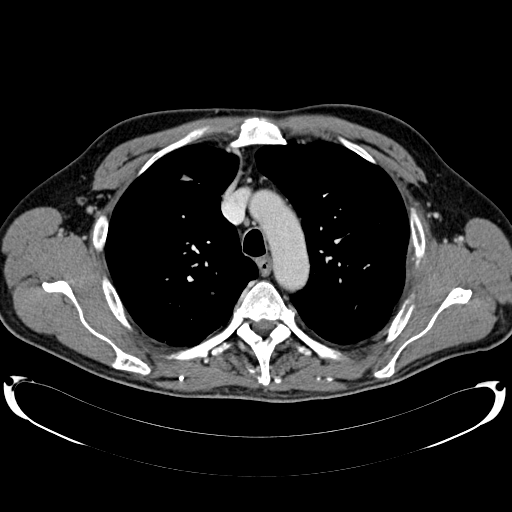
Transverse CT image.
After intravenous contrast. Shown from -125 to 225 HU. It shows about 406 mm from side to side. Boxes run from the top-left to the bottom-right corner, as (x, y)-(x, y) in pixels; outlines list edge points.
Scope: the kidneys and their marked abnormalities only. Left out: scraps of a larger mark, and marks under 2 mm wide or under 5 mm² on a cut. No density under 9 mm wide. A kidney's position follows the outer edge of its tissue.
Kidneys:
No kidney is on this slice, which lies about 22 cm above the level of the kidneys.